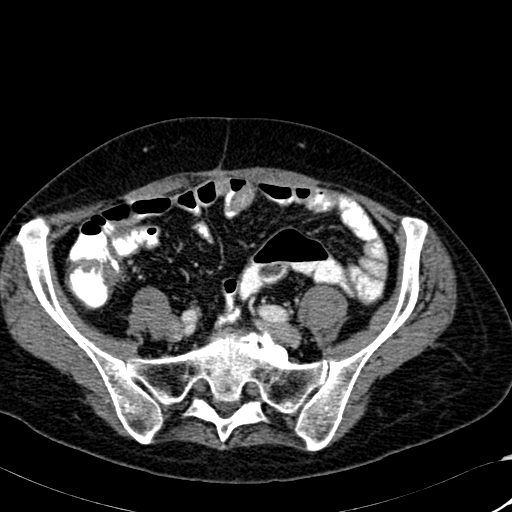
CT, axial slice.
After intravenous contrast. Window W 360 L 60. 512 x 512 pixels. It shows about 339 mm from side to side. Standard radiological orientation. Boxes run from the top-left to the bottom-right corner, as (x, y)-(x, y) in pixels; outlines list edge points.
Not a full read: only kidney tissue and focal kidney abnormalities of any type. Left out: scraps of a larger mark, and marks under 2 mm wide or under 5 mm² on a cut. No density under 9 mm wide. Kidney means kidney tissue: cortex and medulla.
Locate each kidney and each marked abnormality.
This slice is about 7 cm below the level of the kidney and shows no kidney.